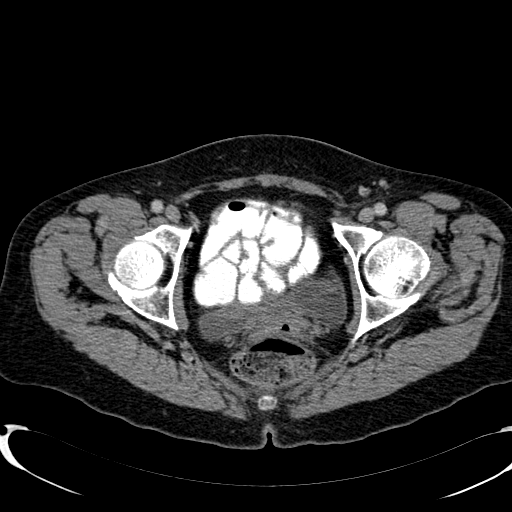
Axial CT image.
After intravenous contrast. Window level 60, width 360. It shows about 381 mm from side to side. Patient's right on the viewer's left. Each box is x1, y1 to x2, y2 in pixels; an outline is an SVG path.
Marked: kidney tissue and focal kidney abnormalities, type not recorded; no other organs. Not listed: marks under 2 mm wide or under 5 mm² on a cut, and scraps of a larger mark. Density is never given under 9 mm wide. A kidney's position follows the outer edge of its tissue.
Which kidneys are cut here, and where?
No kidney is on this slice, which lies about 15 cm below the level of the kidneys.
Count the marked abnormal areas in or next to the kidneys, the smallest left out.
None.